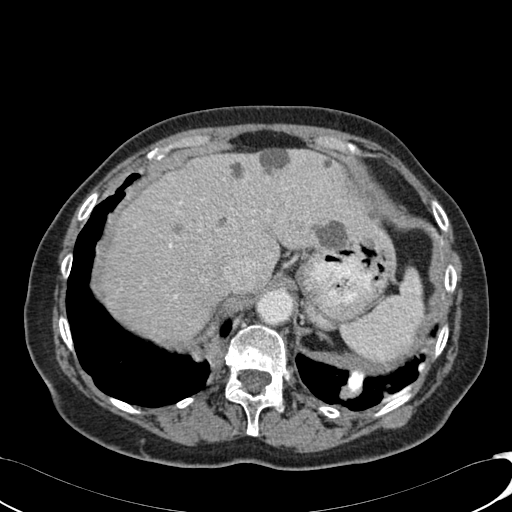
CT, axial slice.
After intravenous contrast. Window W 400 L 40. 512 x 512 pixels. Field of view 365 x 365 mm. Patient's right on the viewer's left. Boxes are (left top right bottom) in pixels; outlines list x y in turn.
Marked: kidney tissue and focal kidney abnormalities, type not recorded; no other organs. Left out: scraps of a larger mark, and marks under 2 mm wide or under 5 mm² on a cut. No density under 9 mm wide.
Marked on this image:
This slice is less than 3 cm above the level of the kidneys and shows no kidney.